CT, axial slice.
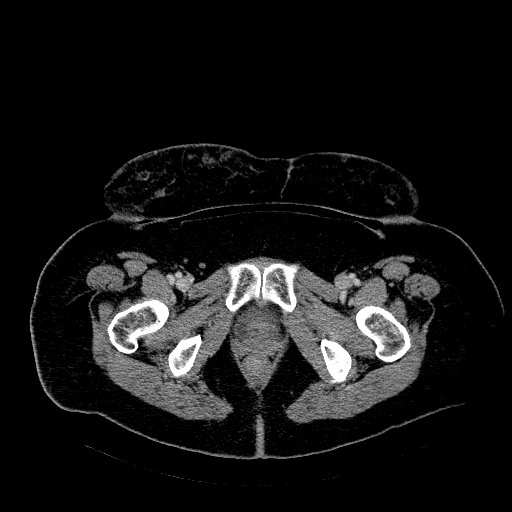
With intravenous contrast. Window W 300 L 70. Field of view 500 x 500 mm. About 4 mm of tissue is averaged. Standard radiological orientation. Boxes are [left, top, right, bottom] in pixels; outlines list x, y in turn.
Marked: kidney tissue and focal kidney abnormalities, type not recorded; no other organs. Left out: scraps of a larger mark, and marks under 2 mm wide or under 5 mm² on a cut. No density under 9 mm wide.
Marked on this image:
No kidney is on this slice, which lies about 24 cm below the level of the kidneys.